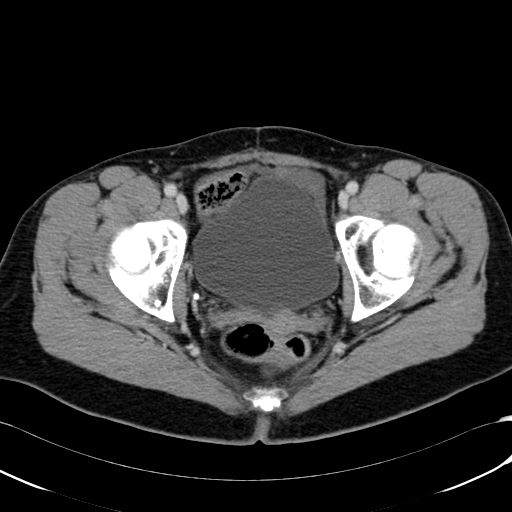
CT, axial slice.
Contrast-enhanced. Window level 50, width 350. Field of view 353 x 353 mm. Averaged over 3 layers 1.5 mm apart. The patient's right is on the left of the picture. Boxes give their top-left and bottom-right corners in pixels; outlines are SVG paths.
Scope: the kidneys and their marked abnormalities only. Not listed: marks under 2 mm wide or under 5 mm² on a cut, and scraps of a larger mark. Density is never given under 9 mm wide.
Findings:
No kidney is on this slice, which lies roughly 15 cm below the level of the kidneys.